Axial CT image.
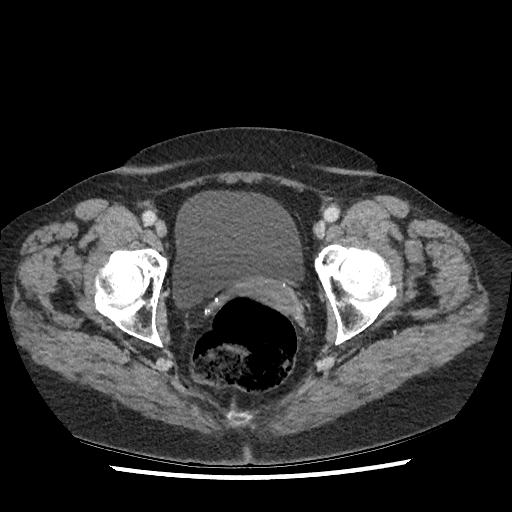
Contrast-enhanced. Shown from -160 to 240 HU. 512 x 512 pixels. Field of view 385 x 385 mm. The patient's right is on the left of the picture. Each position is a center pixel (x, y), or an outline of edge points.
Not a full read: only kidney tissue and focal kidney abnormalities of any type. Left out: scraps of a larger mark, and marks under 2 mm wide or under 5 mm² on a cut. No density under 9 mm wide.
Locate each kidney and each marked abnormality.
The slice lies below the level of the kidneys, by about 17 cm; no kidney tissue is cut.